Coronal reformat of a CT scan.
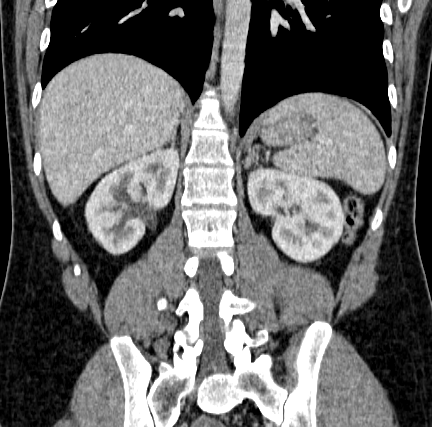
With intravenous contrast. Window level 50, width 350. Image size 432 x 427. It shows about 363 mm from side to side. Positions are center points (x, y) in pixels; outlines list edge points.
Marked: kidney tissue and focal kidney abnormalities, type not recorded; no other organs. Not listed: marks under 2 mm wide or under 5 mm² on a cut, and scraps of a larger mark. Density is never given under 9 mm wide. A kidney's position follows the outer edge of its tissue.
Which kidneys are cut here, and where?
Right kidney tissue: outline (165, 150) (173, 150) (179, 155) (179, 168) (176, 182) (168, 205) (164, 209) (144, 214) (144, 234) (135, 244) (132, 250) (129, 250) (126, 254) (121, 255) (110, 254) (107, 250) (104, 250) (101, 244) (95, 239) (93, 234) (90, 232) (87, 219) (85, 217) (85, 208) (92, 193) (102, 180) (109, 173) (117, 168) (133, 161) (136, 161) (142, 157) (147, 157) (149, 155) (153, 155) (158, 152) (163, 152). Left kidney tissue: outline (254, 170) (282, 170) (290, 175) (297, 175) (299, 177) (311, 177) (313, 179) (318, 179) (327, 184) (334, 191) (339, 198) (345, 223) (339, 241) (331, 250) (328, 251) (324, 257) (317, 261) (310, 261) (304, 263) (301, 261) (296, 261) (289, 257) (277, 246) (275, 240) (272, 237) (274, 219) (270, 216) (259, 216) (252, 209) (247, 184) (249, 183) (249, 177).
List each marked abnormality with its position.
No abnormality is recorded in either kidney on this cut.